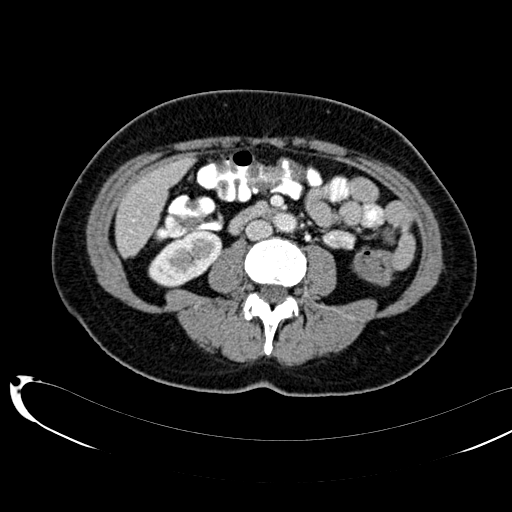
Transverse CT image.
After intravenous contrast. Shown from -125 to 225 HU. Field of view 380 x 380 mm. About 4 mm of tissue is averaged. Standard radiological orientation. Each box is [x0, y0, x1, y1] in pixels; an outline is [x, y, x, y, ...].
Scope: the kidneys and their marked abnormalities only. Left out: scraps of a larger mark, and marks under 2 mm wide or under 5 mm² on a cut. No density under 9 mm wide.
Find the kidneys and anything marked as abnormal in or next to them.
Right kidney [147, 230, 223, 287], cut through its lower pole. The left kidney ends at about this level.
No focal lesion is recorded in the right kidney on this cut.